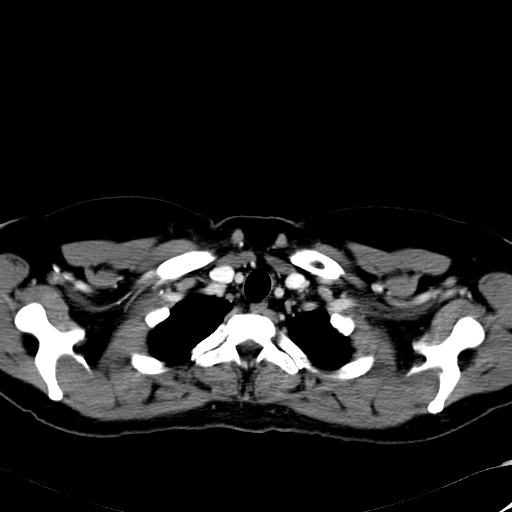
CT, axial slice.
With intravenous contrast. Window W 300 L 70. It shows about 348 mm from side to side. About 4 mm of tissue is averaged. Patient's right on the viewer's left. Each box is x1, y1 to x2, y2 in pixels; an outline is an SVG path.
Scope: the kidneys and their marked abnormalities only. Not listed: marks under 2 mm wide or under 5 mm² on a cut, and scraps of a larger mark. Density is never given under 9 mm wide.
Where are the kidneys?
No kidney is on this slice, which lies roughly 24 cm above the level of the kidneys.
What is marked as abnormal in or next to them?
None.